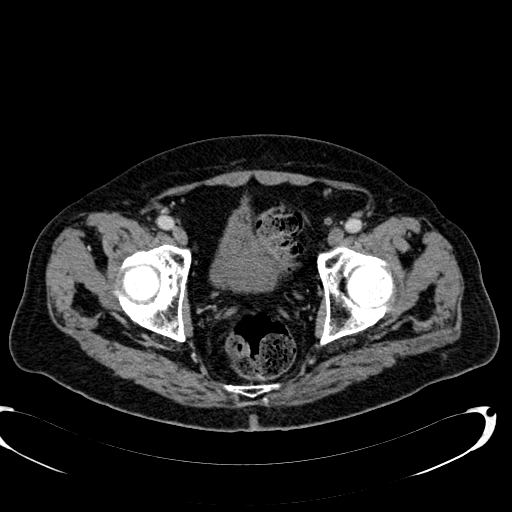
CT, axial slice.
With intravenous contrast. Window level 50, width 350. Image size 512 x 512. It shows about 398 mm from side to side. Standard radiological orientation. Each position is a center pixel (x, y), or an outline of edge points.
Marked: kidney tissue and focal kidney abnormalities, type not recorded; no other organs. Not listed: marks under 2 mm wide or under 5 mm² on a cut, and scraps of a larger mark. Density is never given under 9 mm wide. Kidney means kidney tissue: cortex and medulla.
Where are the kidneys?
This slice is about 17 cm below the level of the kidneys and shows no kidney.
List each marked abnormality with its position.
None.